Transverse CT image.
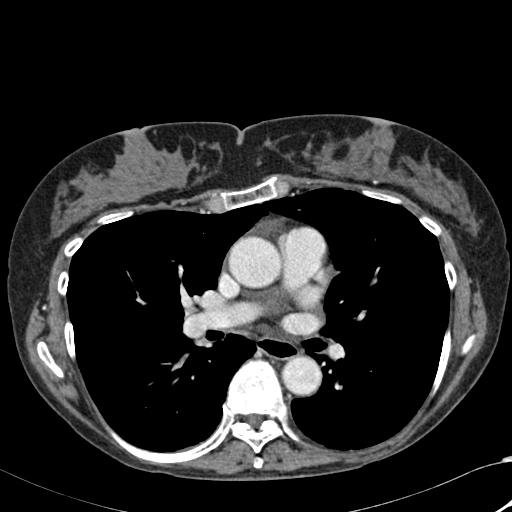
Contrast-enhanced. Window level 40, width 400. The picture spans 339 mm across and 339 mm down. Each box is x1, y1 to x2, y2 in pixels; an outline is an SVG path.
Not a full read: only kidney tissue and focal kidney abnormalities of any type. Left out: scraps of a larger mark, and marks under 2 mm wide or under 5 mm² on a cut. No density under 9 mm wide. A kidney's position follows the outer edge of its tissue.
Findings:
The slice lies above the level of the kidney, by roughly 13 cm; no kidney tissue is cut.